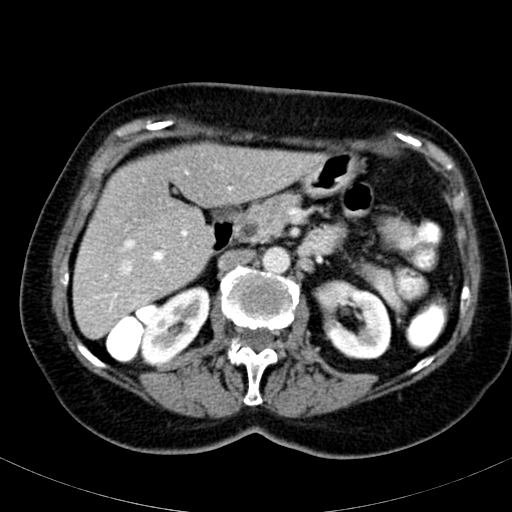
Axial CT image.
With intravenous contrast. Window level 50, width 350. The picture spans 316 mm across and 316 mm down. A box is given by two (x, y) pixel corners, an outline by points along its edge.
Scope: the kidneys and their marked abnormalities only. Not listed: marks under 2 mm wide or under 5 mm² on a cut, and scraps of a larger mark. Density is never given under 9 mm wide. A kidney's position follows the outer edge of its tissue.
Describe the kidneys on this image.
Right kidney tissue: outline (191, 288) (203, 288) (208, 293) (209, 314) (207, 315) (206, 321) (203, 323) (203, 326) (199, 328) (198, 334) (191, 341) (190, 345) (187, 345) (180, 353) (171, 358) (164, 365) (149, 365) (144, 361) (143, 358) (143, 353) (141, 352) (141, 340) (143, 339) (144, 332) (146, 331) (151, 317) (158, 310) (162, 309) (170, 300) (177, 297) (180, 293) (187, 292); the slice crosses its lower pole. Left kidney tissue: outline (332, 282) (342, 282) (343, 284) (350, 285) (356, 290) (373, 293) (375, 297) (378, 297) (382, 301) (382, 304) (386, 308) (387, 315) (389, 316) (391, 337) (389, 341) (389, 347) (387, 348) (386, 352) (379, 356) (378, 358) (355, 358) (354, 356) (345, 355) (344, 353) (340, 352) (338, 348) (335, 348) (334, 344) (327, 337) (327, 315) (326, 312) (319, 305) (318, 290) (324, 285) (331, 284); the slice crosses its interpolar region.
No focal lesion is recorded in either kidney on this cut.